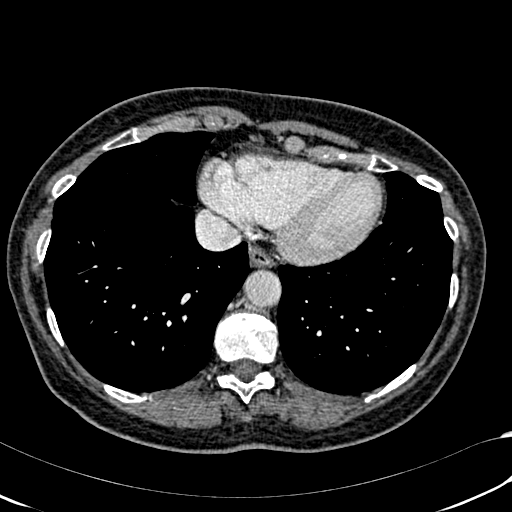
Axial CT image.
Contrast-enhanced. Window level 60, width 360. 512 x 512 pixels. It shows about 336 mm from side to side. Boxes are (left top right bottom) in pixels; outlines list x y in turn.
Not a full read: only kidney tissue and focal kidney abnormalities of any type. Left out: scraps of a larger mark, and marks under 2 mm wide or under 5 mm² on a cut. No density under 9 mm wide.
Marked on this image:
This slice is about 6 cm above the level of the kidneys and shows no kidney.